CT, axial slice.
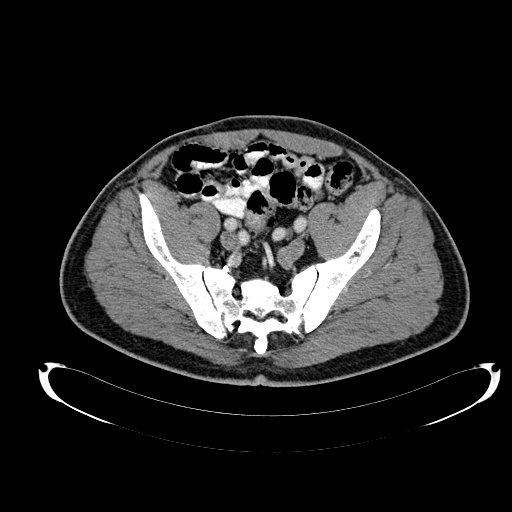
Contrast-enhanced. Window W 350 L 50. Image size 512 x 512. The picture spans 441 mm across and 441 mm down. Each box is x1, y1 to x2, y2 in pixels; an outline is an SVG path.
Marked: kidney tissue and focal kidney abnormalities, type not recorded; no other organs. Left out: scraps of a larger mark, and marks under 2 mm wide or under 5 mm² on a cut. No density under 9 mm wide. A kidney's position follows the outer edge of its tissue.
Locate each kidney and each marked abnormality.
This slice is roughly 10 cm below the level of the kidneys and shows no kidney.